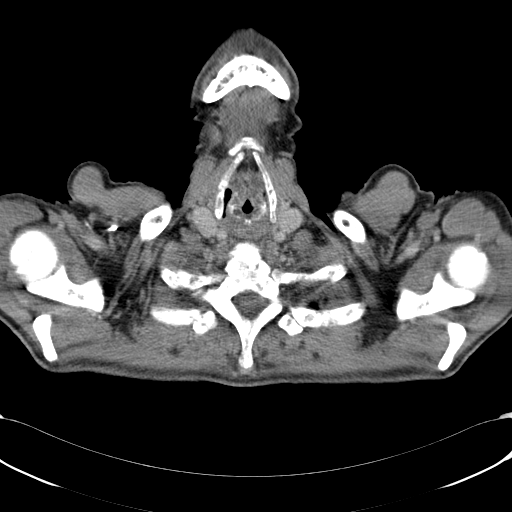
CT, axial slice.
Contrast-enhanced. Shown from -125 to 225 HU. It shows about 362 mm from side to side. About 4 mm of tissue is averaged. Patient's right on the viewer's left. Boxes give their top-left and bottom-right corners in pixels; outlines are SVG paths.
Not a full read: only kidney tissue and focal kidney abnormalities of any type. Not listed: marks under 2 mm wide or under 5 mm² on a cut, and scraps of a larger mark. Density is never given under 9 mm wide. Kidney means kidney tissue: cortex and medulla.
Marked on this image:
No kidney is on this slice, which lies roughly 29 cm above the level of the kidneys.